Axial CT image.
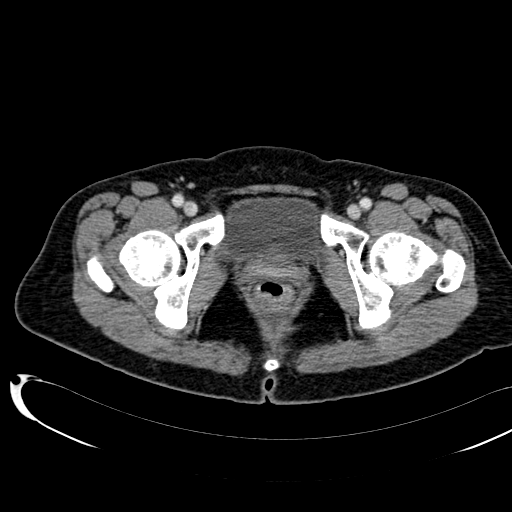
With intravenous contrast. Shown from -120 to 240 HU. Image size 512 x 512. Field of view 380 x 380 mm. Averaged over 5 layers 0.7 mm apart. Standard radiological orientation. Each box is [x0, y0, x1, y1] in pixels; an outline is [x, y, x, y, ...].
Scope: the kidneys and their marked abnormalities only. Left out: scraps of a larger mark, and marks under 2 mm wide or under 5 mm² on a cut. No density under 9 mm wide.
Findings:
This slice is about 18 cm below the level of the kidneys and shows no kidney.